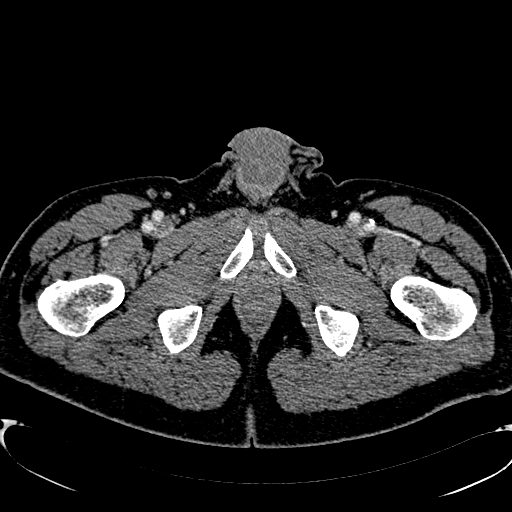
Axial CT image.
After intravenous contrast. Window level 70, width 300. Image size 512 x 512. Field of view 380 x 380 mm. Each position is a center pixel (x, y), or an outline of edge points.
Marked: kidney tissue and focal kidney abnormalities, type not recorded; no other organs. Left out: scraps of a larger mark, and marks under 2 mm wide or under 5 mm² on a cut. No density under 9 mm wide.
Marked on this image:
The slice lies below the level of the kidney, by about 22 cm; no kidney tissue is cut.